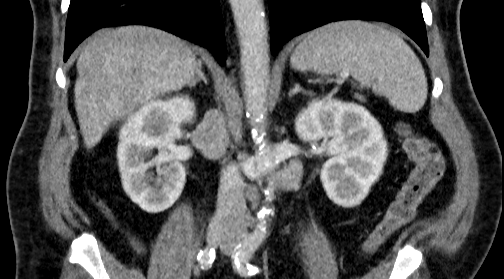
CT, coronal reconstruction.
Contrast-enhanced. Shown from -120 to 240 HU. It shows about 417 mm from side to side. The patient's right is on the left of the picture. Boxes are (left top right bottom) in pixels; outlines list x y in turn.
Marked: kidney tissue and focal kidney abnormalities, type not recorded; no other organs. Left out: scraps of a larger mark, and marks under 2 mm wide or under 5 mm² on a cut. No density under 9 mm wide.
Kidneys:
Right kidney tissue: outline (178 96 186 96 193 104 194 116 191 120 186 121 183 124 180 137 176 145 167 155 169 157 176 158 185 167 185 182 178 198 170 208 161 213 150 214 141 209 133 202 122 181 117 156 120 132 127 119 133 113 144 106 162 99 170 99). Left kidney tissue: outline (328 100 355 103 365 108 382 126 384 137 388 144 388 156 385 161 382 173 372 186 366 198 354 208 343 208 333 202 328 197 321 179 321 171 326 162 332 157 336 157 339 154 338 144 330 136 313 141 304 140 300 137 296 129 297 117 309 106 310 103 318 101 324 102).
No lesion is recorded in either kidney on this cut.